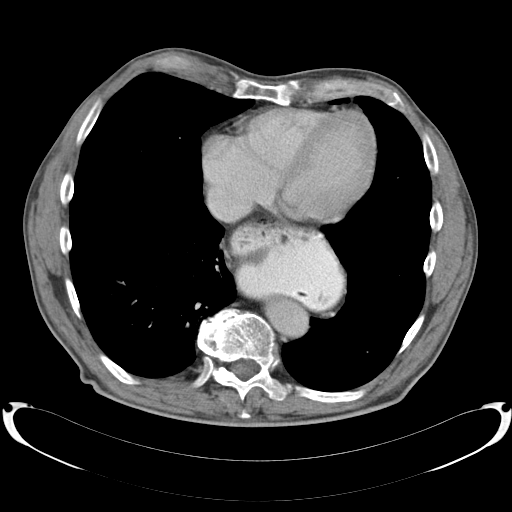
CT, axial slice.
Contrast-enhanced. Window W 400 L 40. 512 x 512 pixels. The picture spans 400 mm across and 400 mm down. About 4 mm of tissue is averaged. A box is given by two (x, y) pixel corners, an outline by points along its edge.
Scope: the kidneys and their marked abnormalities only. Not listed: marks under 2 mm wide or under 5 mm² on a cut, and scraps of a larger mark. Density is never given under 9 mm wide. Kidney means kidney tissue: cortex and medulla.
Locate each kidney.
No kidney is on this slice, which lies less than 3 cm above the level of the kidneys.
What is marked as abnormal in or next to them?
None.